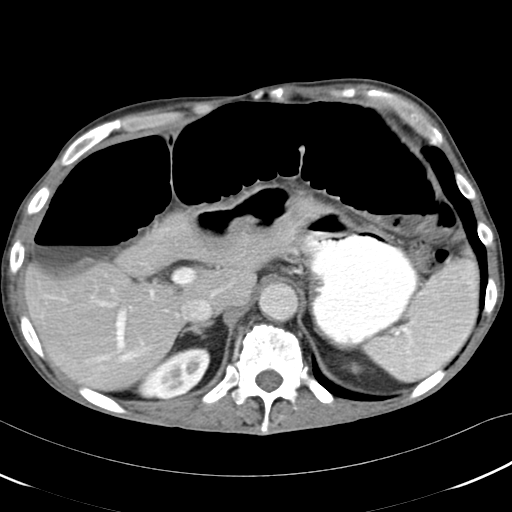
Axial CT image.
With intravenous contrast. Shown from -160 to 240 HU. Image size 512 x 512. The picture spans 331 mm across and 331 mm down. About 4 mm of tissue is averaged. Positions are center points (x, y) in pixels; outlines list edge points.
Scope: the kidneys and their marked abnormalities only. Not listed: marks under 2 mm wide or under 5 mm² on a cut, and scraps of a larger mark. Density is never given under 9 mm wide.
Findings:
Right kidney tissue: outline (187, 351) (204, 351) (208, 355) (208, 366) (204, 371) (201, 379) (193, 387) (185, 393) (170, 398) (160, 398) (154, 395) (146, 396) (142, 394) (141, 385) (144, 382) (144, 380) (151, 376) (166, 361); the slice crosses its upper pole. This cut lies at the very end of the left kidney.
No focal abnormality is marked in the right kidney on this image.